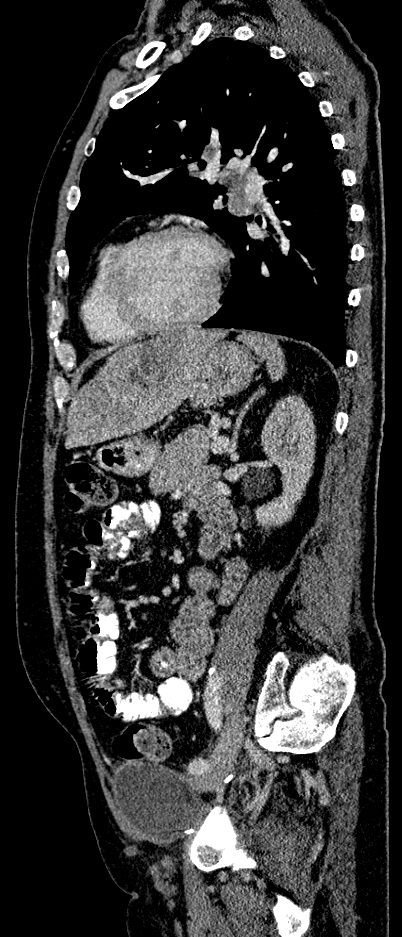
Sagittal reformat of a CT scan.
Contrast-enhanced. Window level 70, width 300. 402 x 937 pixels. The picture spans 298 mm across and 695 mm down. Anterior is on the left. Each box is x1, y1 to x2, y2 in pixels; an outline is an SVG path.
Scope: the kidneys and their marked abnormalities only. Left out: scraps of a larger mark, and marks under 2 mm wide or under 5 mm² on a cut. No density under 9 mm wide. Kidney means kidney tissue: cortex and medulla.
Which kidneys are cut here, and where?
The left renal parenchyma is at x1=256 y1=394 x2=319 y2=527.
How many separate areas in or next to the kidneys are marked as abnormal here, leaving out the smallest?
None.
No abnormality is recorded in the left kidney on this cut.